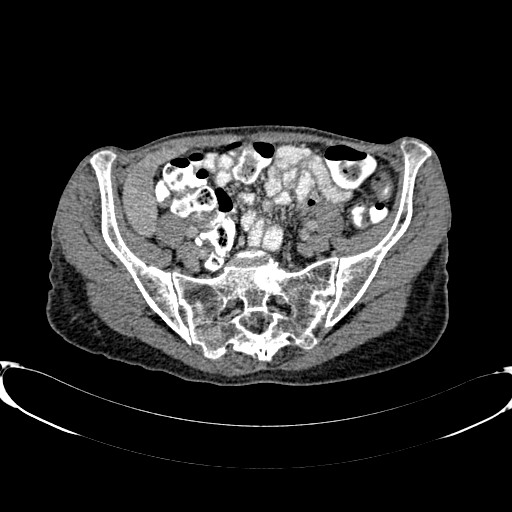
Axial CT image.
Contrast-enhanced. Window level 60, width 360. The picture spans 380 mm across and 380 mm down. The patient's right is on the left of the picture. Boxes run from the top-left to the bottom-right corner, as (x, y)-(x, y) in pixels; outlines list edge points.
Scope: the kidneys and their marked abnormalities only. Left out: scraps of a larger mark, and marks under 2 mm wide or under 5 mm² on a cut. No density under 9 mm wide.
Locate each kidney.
The slice lies below the level of the kidneys, by about 6 cm; no kidney tissue is cut.
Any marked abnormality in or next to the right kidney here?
No.
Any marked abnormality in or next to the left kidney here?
No.